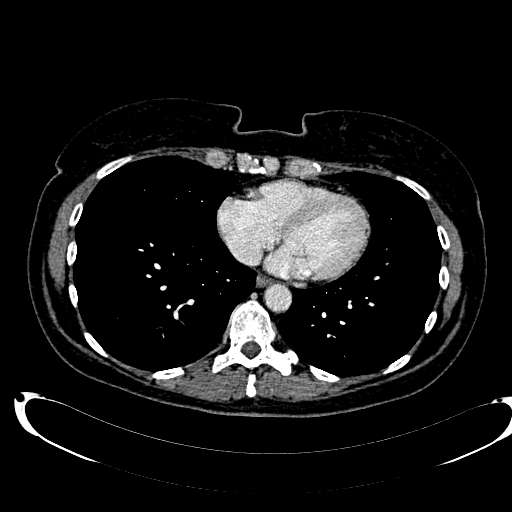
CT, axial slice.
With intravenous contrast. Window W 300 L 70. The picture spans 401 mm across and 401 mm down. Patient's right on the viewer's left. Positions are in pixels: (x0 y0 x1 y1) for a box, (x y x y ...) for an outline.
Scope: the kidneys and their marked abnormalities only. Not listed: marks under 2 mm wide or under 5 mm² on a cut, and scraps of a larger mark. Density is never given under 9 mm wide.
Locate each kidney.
The slice lies above the level of the kidneys, by about 9 cm; no kidney tissue is cut.
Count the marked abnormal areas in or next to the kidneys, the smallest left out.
None.